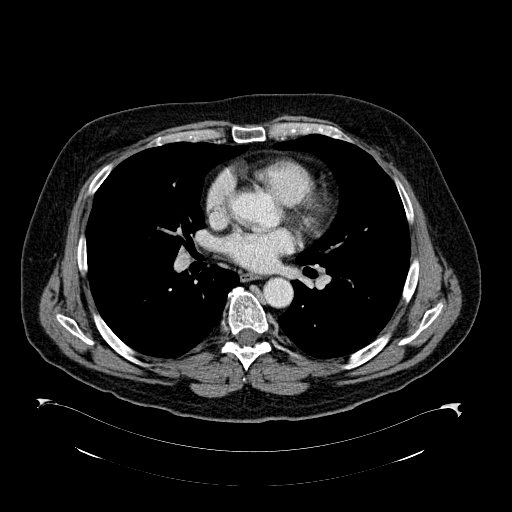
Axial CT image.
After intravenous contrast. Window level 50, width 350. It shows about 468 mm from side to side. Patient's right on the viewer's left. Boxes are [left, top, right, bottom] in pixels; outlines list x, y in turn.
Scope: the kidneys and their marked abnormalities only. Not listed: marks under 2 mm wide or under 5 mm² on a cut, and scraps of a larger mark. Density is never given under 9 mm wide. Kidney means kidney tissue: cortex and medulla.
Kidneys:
This slice is roughly 12 cm above the level of the kidneys and shows no kidney.